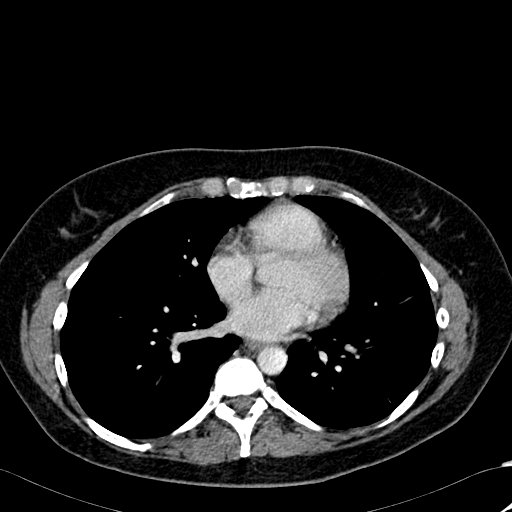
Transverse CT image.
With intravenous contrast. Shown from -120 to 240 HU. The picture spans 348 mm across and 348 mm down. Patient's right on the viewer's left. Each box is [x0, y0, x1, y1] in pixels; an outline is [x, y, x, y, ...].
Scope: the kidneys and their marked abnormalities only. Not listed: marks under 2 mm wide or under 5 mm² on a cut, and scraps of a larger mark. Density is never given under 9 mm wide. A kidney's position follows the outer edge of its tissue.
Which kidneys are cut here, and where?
The slice lies above the level of the kidneys, by roughly 9 cm; no kidney tissue is cut.
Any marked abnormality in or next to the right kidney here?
No.
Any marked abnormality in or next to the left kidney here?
No.